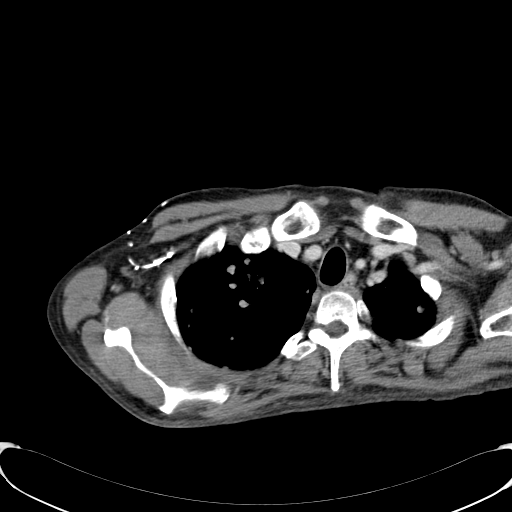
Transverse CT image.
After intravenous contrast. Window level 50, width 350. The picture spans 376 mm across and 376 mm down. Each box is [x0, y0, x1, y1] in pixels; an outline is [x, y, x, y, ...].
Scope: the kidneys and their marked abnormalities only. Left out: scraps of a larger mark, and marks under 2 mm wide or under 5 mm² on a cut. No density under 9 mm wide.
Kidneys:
No kidney is on this slice, which lies about 23 cm above the level of the kidneys.